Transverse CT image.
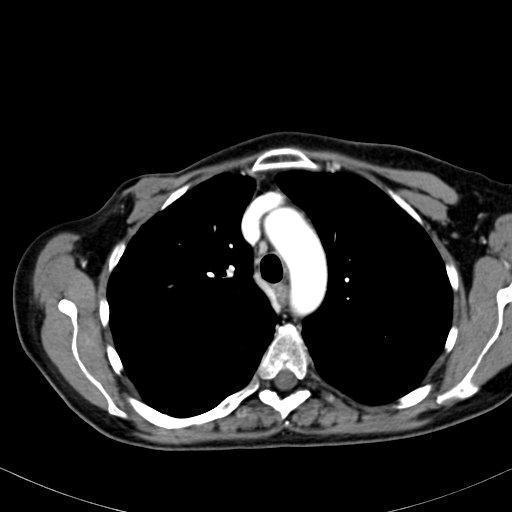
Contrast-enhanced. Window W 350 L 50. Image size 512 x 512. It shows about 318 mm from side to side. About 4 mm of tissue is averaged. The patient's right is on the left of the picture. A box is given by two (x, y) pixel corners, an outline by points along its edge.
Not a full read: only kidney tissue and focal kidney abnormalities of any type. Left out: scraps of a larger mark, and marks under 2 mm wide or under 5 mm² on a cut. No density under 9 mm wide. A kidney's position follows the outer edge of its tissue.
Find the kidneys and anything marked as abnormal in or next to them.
This slice is about 18 cm above the level of the kidneys and shows no kidney.